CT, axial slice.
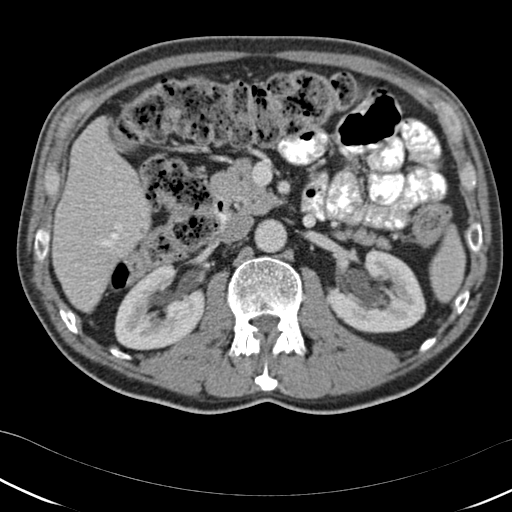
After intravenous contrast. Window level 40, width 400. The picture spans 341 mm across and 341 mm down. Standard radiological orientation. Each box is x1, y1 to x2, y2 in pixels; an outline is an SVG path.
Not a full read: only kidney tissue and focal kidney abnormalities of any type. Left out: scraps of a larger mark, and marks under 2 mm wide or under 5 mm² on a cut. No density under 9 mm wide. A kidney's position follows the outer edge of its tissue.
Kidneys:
The right renal parenchyma is at x1=113 y1=264 x2=206 y2=352, cut through its interpolar region. Left kidney x1=328 y1=249 x2=427 y2=334, cut through its interpolar region.
No focal abnormality is marked in either kidney on this image.